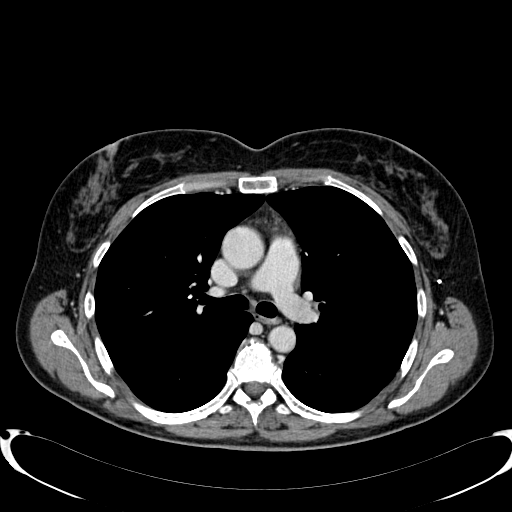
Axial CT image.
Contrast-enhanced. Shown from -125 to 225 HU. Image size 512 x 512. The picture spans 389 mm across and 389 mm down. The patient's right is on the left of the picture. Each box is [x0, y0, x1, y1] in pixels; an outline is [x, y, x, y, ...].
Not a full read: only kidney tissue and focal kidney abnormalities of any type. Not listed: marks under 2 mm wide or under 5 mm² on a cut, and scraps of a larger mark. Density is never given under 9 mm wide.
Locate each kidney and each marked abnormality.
No kidney is on this slice, which lies about 15 cm above the level of the kidneys.